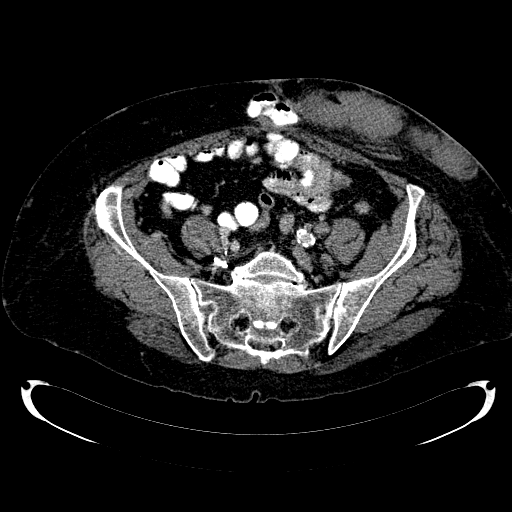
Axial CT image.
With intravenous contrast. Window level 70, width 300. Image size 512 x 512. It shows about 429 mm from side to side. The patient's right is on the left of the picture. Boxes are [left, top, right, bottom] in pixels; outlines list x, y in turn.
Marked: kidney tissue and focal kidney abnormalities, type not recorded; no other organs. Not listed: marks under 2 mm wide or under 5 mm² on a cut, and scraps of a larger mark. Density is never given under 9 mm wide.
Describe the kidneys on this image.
No kidney is on this slice, which lies about 8 cm below the level of the kidney.